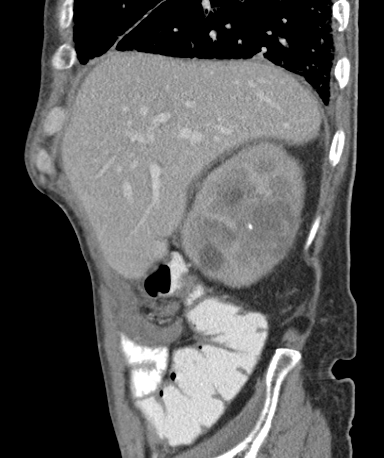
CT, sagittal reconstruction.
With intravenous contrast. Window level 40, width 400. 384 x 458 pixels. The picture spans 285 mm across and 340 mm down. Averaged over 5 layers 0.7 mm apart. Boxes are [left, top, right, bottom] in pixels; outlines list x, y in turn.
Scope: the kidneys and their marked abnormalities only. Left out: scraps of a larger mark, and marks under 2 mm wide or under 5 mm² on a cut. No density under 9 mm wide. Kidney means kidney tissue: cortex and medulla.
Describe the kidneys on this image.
Right kidney tissue: outline [263, 142, 270, 143, 281, 148, 287, 155, 294, 160, 301, 173, 305, 177, 302, 182, 303, 208, 299, 213, 299, 224, 297, 228, 292, 232, 293, 238, 291, 241, 286, 241, 283, 239, 282, 233, 285, 227, 292, 219, 294, 213, 294, 209, 292, 206, 293, 203, 289, 195, 289, 191, 286, 188, 263, 188, 240, 199, 227, 200, 224, 202, 213, 202, 211, 204, 210, 210, 215, 214, 230, 218, 236, 226, 235, 234, 251, 245, 246, 248, 247, 250, 260, 253, 271, 253, 275, 255, 279, 253, 284, 254, 281, 257, 276, 265, 268, 271, 261, 273, 257, 279, 251, 283, 244, 286, 229, 286, 217, 279, 209, 277, 206, 273, 217, 269, 222, 264, 225, 260, 222, 254, 212, 245, 209, 245, 203, 255, 202, 259, 205, 271, 201, 271, 192, 264, 184, 252, 181, 244, 181, 229, 185, 218, 198, 194, 201, 184, 208, 174, 221, 163, 245, 148].
| Finding and side | Description | Size on this cut | Attenuation | Position |
|---|---|---|---|---|
| focal lesion, right kidney | posterior part | 66 mm | average density 45 HU, similar to the adjacent parenchyma (55 HU) | outline [281, 187, 287, 188, 289, 190, 290, 196, 293, 201, 293, 207, 295, 210, 292, 220, 284, 230, 282, 235, 282, 236, 290, 245, 285, 249, 287, 252, 273, 255, 268, 253, 258, 253, 246, 250, 245, 247, 249, 246, 250, 244, 235, 235, 236, 227, 231, 220, 227, 217, 220, 216, 210, 212, 212, 202, 226, 202, 242, 198, 262, 188] |